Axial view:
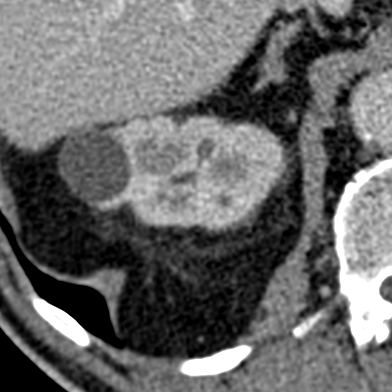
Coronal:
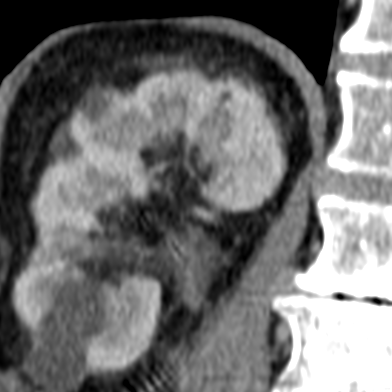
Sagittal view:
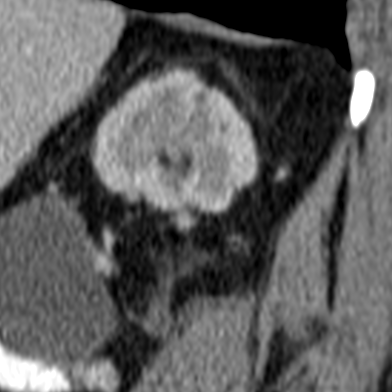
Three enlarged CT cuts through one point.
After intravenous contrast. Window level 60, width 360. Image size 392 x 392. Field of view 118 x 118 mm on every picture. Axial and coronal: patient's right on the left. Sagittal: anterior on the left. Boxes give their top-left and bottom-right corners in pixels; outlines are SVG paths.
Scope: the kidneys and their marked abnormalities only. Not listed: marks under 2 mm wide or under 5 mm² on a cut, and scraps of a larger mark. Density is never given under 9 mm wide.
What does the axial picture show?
Right kidney tissue: outline M190 115L197 118H226L230 121H240L249 124L265 132L278 145L284 159L281 184L272 200L254 218L239 221L220 232H207L193 226H138L118 212H110L106 209L94 207L95 201H109L121 195L126 190L129 179L132 176L129 157L120 139L111 135L112 129L128 126L141 118L172 117L177 126H182L189 119Z.
24 by 22 mm abnormality of the right kidney, lateral part, outline M83 126H98L105 132L120 138L129 156L132 177L126 187V191L110 201H83L79 198H73L69 191V185L58 174V156L66 142L67 135L73 129H79Z; attenuation near 5 HU, close to water in density. Abnormality of the right kidney, anterior part, 5 by 4 mm, at x1=170 y1=110 x2=191 y2=128. 8 by 6 mm abnormality of the right kidney, outline M201 138H211L215 142V154L211 155L203 163H198L196 160L197 156L195 154V144Z. Right renal abnormality, at x1=216 y1=193 x2=236 y2=211; under 5 mm on this cut.
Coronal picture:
Right kidney tissue: in two parts, outline M144 57H186L200 67L219 69L223 76H230L234 69H241L246 76L258 81L277 109V120L281 128L284 143V161L280 179L263 206L253 207L242 212L199 210L207 204L212 185L211 172L204 159L203 150L196 143L180 136L173 130L169 128L165 129L143 148L139 154L138 159L149 178L146 191L134 200L120 203L110 211L101 212L96 218L90 244L74 249L87 263L90 279L77 280L70 278L63 284L55 287L52 291L49 304L44 310L40 328L37 331H30L18 316L13 301V283L36 243L37 228L33 205L34 200L51 169L53 158H70L81 154L80 145L70 121L73 109L76 106L83 105L92 119L100 124L104 113L112 104L109 95L110 89L118 86H130L138 82L143 77L146 70L138 59Z and outline M132 275L146 277L157 284L161 305L152 344L120 371L89 376L86 373L85 365L89 347L99 336L101 328L108 318L107 305L101 293V287L107 281H119Z.
Right renal abnormality, outline M69 278L88 280L100 288L107 304L108 319L101 329L99 337L89 348L85 362L86 375L83 384L74 391H50L30 384L27 380L23 369V361L27 351L18 338L30 331H36L40 327L44 309L49 303L52 289Z; partly outside the picture. Abnormality of the right kidney, outline M62 122H70L72 124L75 134L80 143L82 155L72 158L56 157L52 155L51 143L55 133V129L57 125Z; seen only at its margin on this cut. Abnormality of the right kidney, 12 by 9 mm, outline M101 84H105L107 87L112 98V107L104 116L102 125H98L90 119L81 99L91 88Z. Abnormality of the right kidney, lateral part, at x1=83 y1=165 x2=106 y2=179. 6 by 4 mm abnormality of the right kidney, medial part, at x1=213 y1=90 x2=234 y2=114.
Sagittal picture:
Right kidney tissue: x1=89 y1=63 x2=261 y2=216.
Abnormality of the right kidney, outline M47 195L65 197L77 208L78 216L86 228L87 240L94 257L95 269L102 278L105 291L115 307L114 322L95 354L84 363L75 366L56 365L35 359L13 346L0 333V217L13 208Z; partly outside the picture. Abnormality of the right kidney, posterior part, 6 by 5 mm, at x1=191 y1=91 x2=210 y2=113.
Axial x1=216 y1=193 x2=236 y2=211, coronal x1=213 y1=90 x2=234 y2=114 and sagittal x1=191 y1=91 x2=210 y2=113 show the same abnormality: right kidney.